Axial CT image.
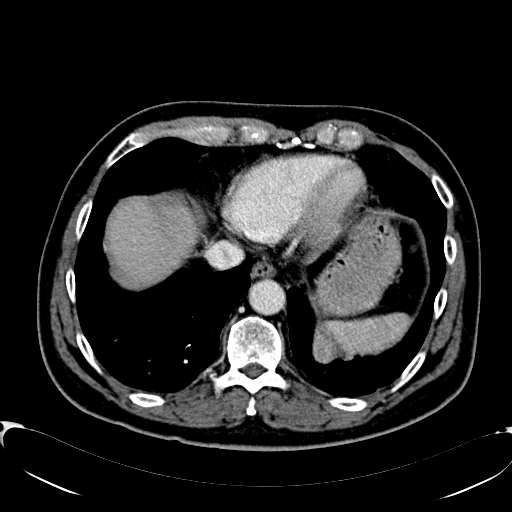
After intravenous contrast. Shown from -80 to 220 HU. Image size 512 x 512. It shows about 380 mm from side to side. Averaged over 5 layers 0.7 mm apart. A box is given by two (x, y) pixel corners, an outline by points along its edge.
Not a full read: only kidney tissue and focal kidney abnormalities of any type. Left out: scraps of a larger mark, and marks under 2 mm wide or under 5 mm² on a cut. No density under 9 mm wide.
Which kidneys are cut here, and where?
This slice is roughly 5 cm above the level of the kidney and shows no kidney.
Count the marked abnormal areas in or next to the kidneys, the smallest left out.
None.